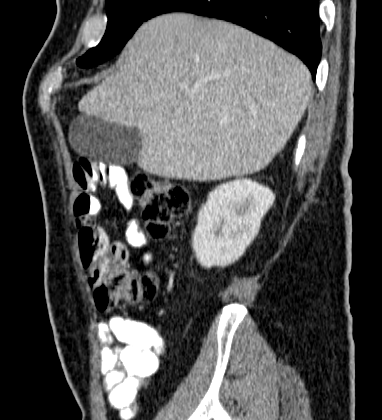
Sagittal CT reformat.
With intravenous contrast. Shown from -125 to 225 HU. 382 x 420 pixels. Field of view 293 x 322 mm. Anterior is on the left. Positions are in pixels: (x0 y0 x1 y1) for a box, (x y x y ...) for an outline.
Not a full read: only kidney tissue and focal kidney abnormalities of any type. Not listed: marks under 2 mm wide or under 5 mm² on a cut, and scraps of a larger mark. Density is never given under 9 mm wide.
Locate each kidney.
Right kidney tissue: outline (233 180 253 180 258 184 263 184 267 188 269 188 273 192 274 199 272 207 268 210 261 220 260 229 257 232 250 246 237 260 232 262 229 266 211 266 209 268 200 264 193 250 193 233 197 226 199 211 207 202 209 193 214 188 221 184 231 182).
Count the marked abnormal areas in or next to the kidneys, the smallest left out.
None.
No focal abnormality is recorded in the right kidney on this cut.